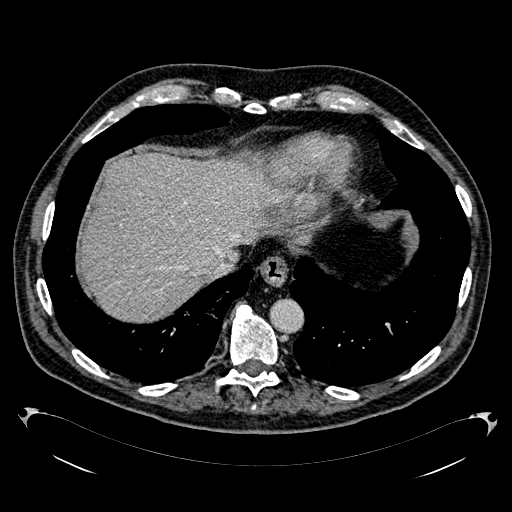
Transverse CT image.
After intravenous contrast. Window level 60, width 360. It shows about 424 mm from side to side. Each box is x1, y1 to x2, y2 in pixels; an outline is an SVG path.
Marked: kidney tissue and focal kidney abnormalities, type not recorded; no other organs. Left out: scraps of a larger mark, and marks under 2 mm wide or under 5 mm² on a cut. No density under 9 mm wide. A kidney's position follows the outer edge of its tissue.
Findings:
This slice is about 6 cm above the level of the kidney and shows no kidney.